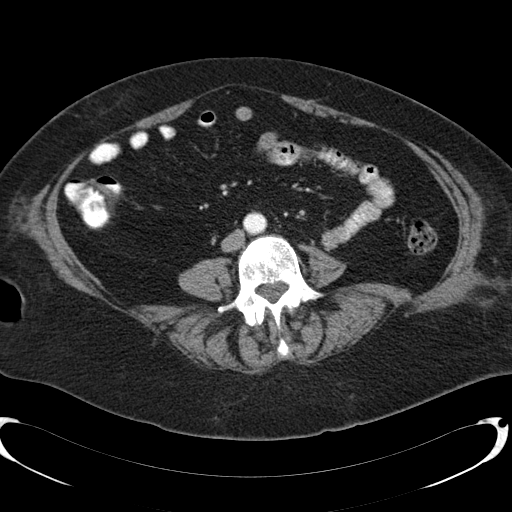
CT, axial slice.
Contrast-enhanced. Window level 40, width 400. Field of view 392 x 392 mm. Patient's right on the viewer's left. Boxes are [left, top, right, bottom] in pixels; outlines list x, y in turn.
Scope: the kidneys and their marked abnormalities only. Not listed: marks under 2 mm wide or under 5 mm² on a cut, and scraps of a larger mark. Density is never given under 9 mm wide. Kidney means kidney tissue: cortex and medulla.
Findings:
The slice lies below the level of the kidneys, by less than 3 cm; no kidney tissue is cut.